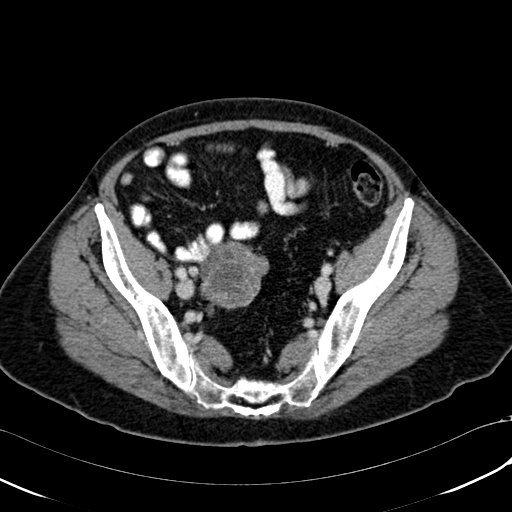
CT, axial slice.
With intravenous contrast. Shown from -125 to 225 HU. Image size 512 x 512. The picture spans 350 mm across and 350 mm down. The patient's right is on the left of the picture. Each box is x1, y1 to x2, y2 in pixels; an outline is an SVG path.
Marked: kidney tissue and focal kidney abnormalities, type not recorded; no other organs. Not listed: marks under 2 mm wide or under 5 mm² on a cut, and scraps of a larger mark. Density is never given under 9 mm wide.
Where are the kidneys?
This slice is about 9 cm below the level of the kidneys and shows no kidney.
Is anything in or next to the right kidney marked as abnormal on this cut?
No.
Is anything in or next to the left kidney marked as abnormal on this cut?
No.